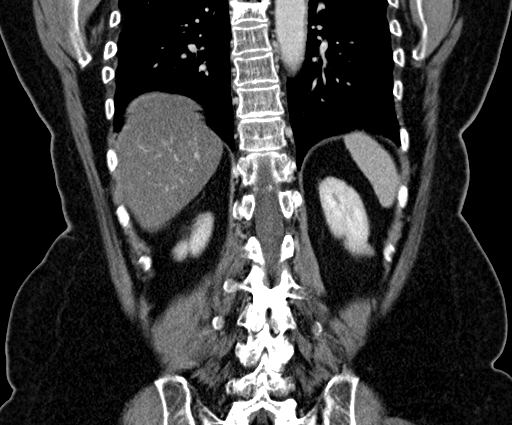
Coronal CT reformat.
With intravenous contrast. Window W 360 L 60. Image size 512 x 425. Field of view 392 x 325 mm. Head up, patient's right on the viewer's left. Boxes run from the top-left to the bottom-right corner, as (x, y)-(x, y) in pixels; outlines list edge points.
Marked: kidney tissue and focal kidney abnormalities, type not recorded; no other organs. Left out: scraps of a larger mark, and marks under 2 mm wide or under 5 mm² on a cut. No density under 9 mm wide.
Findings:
Right kidney tissue: outline (204, 214) (209, 214) (213, 220) (213, 228) (207, 240) (205, 247) (200, 252) (196, 254) (189, 253) (185, 258) (176, 259) (174, 256) (174, 251) (177, 245) (183, 241) (189, 241) (192, 238) (193, 236) (192, 232) (195, 224) (197, 220). Left kidney tissue: outline (331, 177) (337, 178) (354, 190) (359, 197) (365, 209) (369, 222) (370, 233) (368, 243) (372, 249) (372, 253) (361, 253) (352, 251) (347, 246) (346, 240) (342, 236) (337, 236) (331, 229) (321, 204) (319, 187) (320, 183) (323, 180).
No abnormality is recorded in either kidney on this cut.